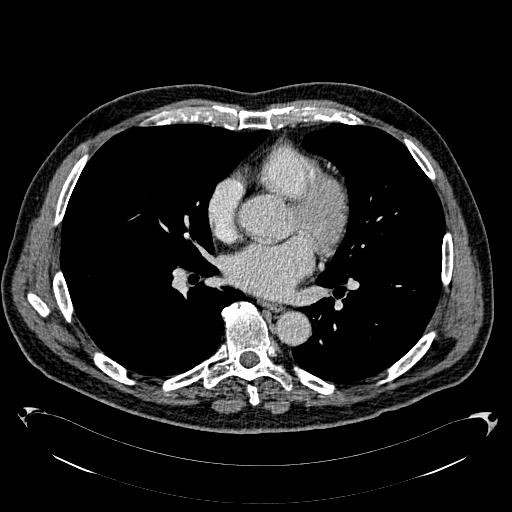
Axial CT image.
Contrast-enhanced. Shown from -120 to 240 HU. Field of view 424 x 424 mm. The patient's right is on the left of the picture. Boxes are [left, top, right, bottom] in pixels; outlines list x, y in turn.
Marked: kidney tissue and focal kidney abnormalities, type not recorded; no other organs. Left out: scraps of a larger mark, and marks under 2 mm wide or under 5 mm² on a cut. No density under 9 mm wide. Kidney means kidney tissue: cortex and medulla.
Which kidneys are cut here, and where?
The slice lies above the level of the kidney, by about 12 cm; no kidney tissue is cut.
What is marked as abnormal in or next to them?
None.